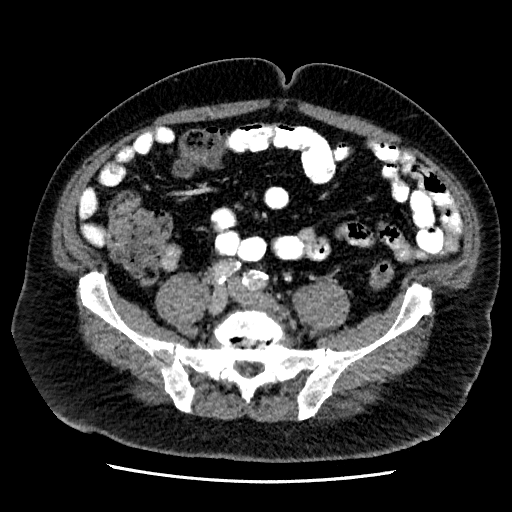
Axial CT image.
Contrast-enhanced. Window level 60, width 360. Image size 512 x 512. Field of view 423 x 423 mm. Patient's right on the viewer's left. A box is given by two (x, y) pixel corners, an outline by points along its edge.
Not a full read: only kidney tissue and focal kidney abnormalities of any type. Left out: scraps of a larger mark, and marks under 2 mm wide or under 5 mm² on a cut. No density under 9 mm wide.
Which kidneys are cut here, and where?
The slice lies below the level of the kidneys, by roughly 3 cm; no kidney tissue is cut.
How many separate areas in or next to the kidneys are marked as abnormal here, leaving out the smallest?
None.